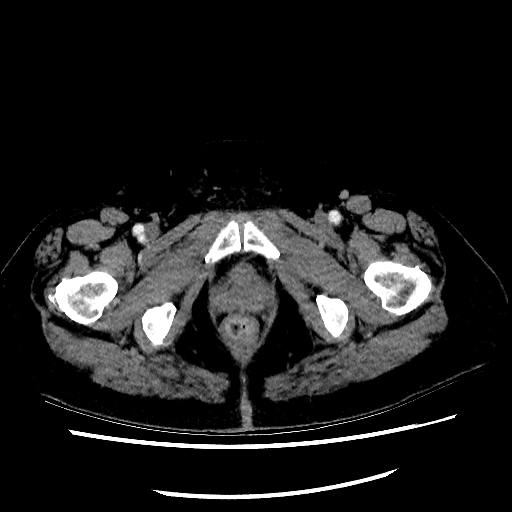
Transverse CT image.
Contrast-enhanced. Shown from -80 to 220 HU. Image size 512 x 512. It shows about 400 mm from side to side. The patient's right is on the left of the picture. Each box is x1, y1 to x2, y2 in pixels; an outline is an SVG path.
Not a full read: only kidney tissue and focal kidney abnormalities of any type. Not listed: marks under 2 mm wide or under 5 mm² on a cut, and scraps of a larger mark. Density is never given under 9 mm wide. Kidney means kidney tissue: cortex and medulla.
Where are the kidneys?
No kidney is on this slice, which lies roughly 17 cm below the level of the kidneys.
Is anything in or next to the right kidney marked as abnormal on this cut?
No.
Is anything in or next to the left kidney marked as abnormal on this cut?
No.